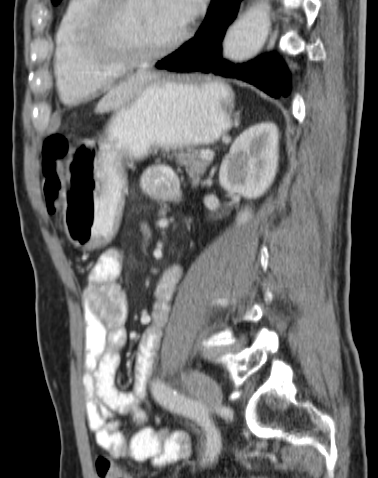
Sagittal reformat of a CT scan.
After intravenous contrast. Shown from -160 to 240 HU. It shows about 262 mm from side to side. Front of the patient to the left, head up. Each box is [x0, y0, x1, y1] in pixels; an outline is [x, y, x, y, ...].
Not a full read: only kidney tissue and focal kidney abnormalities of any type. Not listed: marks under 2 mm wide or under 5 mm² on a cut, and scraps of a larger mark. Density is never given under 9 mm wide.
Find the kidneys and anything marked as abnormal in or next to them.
Left kidney [218, 119, 281, 201].
No lesion is recorded in the left kidney on this cut.